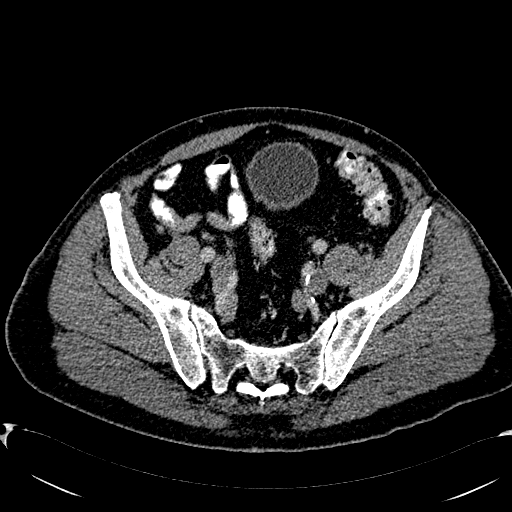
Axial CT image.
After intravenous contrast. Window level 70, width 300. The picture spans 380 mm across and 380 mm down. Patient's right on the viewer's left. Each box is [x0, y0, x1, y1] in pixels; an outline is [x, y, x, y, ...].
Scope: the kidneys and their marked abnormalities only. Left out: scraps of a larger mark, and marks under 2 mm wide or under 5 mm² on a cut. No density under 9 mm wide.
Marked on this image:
No kidney is on this slice, which lies about 11 cm below the level of the kidney.